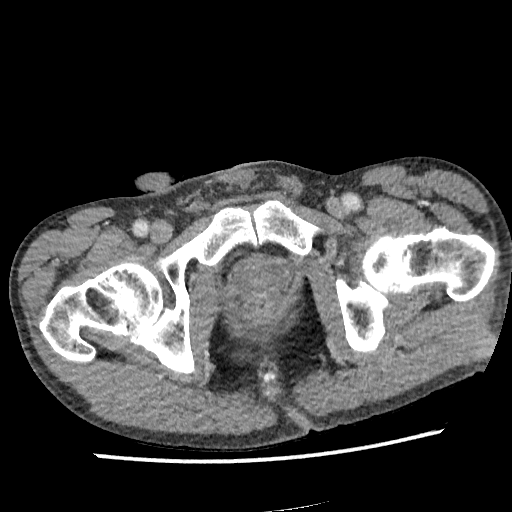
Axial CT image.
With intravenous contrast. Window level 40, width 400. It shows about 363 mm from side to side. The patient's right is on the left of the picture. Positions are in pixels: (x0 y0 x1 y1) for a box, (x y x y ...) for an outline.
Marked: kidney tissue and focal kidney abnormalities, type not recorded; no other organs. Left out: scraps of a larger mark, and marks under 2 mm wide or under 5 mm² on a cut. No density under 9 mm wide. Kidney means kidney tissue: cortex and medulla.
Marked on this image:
This slice is about 17 cm below the level of the kidneys and shows no kidney.